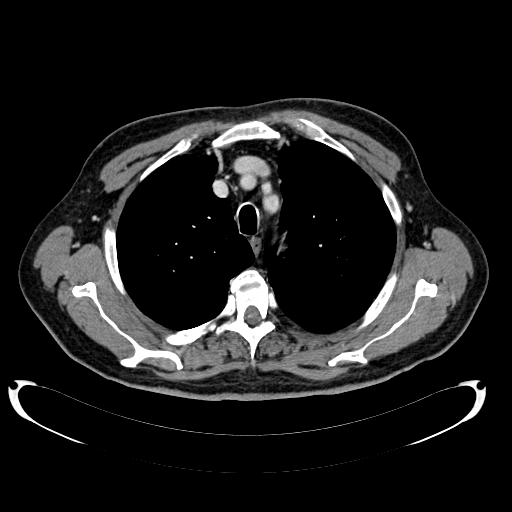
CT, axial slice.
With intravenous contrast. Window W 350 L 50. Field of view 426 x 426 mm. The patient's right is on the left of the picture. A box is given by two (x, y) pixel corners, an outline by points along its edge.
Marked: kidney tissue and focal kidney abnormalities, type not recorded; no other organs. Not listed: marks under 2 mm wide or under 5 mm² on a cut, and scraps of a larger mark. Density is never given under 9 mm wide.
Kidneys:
No kidney is on this slice, which lies roughly 21 cm above the level of the kidneys.